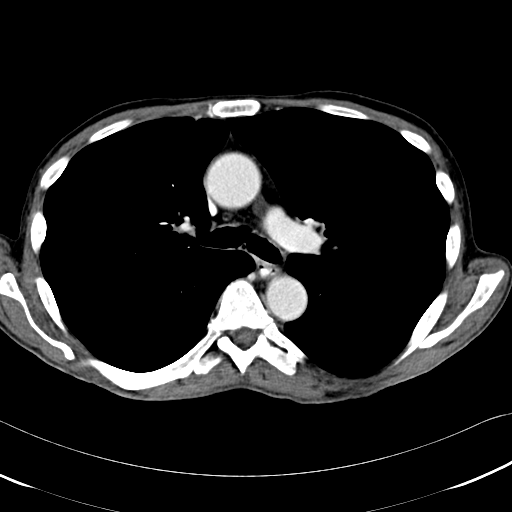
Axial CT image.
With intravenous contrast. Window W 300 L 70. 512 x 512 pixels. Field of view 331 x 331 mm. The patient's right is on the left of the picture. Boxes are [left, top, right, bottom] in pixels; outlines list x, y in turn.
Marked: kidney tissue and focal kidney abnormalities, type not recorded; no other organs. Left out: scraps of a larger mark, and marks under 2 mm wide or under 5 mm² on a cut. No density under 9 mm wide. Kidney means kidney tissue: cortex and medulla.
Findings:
The slice lies above the level of the kidneys, by about 13 cm; no kidney tissue is cut.